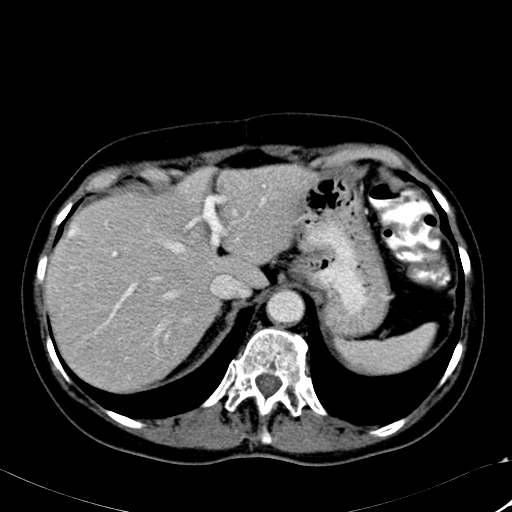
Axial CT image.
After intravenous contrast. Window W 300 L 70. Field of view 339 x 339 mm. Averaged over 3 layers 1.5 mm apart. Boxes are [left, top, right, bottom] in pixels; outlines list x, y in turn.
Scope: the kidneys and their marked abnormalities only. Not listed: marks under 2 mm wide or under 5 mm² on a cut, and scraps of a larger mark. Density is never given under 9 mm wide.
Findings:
The slice lies above the level of the kidney, by less than 3 cm; no kidney tissue is cut.